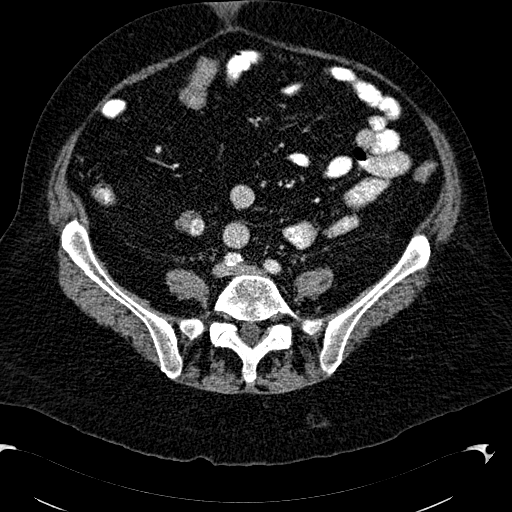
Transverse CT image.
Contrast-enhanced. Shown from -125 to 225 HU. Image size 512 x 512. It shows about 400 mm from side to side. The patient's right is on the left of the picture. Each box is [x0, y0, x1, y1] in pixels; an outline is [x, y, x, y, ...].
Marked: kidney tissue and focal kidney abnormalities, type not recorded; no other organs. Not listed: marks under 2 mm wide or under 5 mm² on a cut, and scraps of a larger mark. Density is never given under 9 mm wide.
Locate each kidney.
This slice is roughly 4 cm below the level of the kidneys and shows no kidney.
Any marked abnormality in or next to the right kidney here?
No.
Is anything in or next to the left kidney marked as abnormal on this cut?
No.